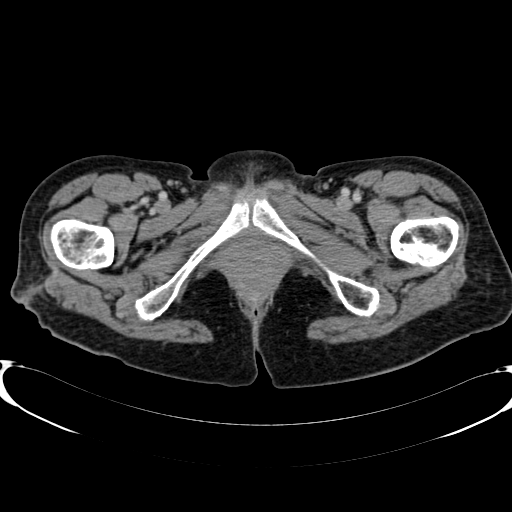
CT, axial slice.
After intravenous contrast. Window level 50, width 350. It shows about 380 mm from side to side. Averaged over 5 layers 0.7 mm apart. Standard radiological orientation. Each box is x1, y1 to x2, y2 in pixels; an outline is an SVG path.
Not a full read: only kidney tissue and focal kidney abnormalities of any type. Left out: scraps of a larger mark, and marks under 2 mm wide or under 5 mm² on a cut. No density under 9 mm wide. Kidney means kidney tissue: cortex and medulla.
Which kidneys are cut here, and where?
This slice is roughly 20 cm below the level of the kidneys and shows no kidney.
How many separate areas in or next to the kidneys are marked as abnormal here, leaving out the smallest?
None.